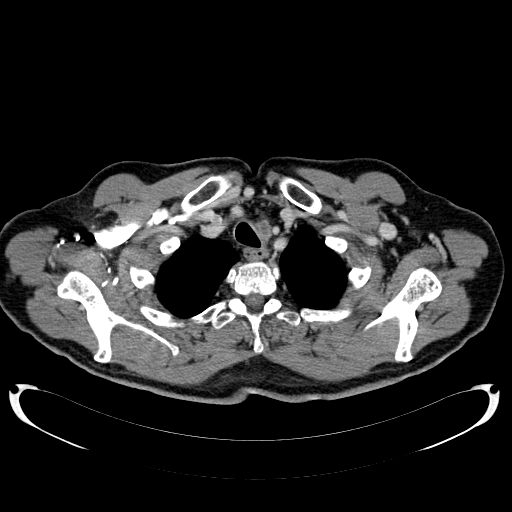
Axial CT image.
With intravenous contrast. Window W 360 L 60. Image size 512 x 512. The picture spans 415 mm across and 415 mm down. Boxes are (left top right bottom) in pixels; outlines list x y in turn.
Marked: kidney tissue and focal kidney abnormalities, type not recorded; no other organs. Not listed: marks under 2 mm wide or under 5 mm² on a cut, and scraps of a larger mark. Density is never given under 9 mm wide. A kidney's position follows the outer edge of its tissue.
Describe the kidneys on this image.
The slice lies above the level of the kidneys, by about 23 cm; no kidney tissue is cut.